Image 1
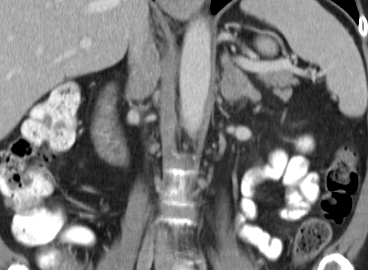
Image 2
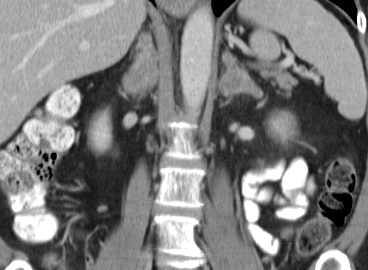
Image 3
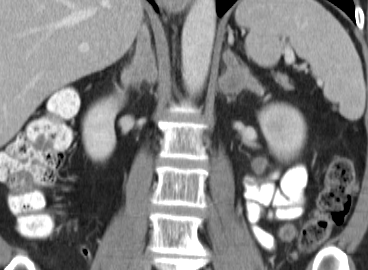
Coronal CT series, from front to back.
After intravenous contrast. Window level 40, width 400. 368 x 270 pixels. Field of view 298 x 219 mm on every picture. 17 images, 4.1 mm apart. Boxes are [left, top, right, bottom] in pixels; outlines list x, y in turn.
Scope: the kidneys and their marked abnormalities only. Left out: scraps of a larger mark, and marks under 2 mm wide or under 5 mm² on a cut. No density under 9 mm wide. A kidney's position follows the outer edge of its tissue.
Left kidney: first seen on image 2. Right kidney: first seen on image 2. No focal lesion is marked on images 1 to 3.
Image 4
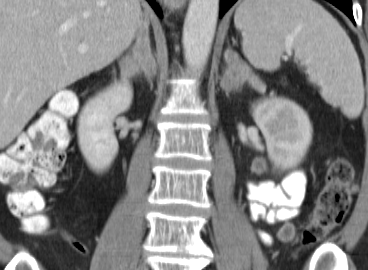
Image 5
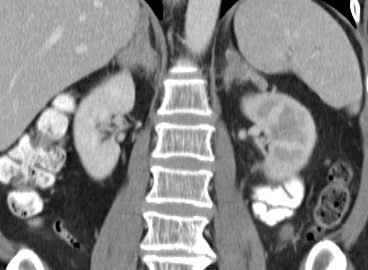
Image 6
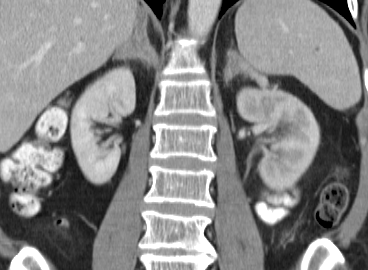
Image 5: right kidney [72, 72, 137, 182] and left kidney [239, 90, 318, 185]. The left kidney shows a focal lesion that goes on past image 6.
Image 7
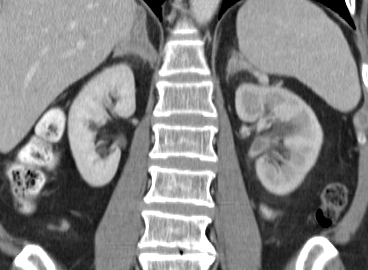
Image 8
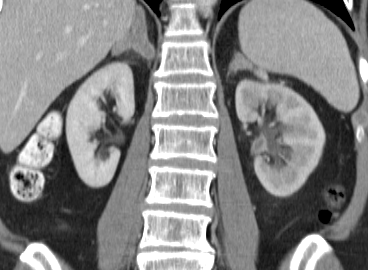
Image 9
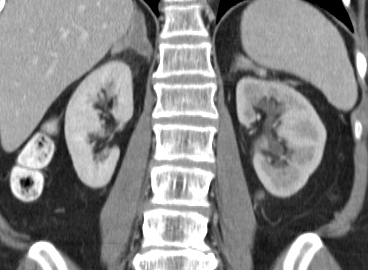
Image 7: right kidney [66, 62, 138, 189] and left kidney outline [244, 83, 259, 86, 278, 86, 287, 89, 298, 96, 311, 108, 320, 124, 323, 140, 320, 153, 315, 165, 305, 177, 302, 183, 295, 190, 287, 195, 274, 195, 266, 190, 257, 176, 256, 160, 263, 154, 267, 154, 272, 157, 275, 161, 277, 161, 279, 164, 280, 164, 283, 159, 287, 156, 287, 150, 284, 147, 284, 135, 288, 132, 291, 128, 286, 122, 274, 122, 265, 117, 262, 117, 253, 122, 242, 122, 236, 112, 235, 99, 237, 89]. 20 x 12 mm lesion in the left renal pelvis, seen from image 6 to 9; on image 7 it is at [248, 136, 269, 158]; average density 55 HU, lower than the kidney tissue beside it (about 85 HU).
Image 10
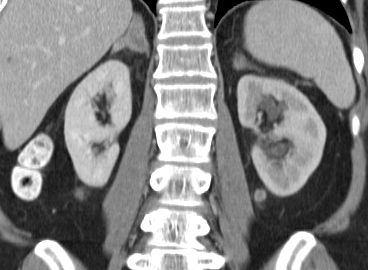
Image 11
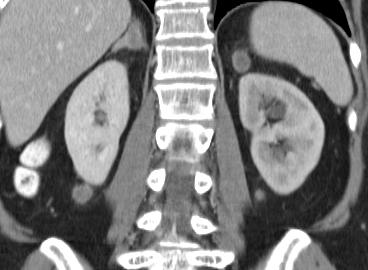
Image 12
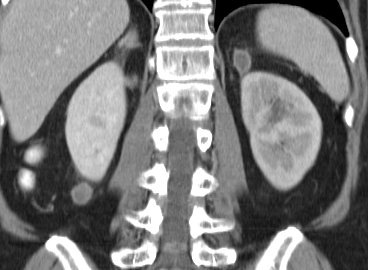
On image 12, right kidney [64, 60, 127, 182] and left kidney [239, 69, 324, 192].
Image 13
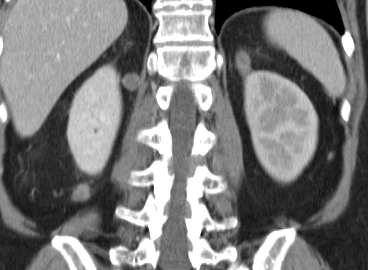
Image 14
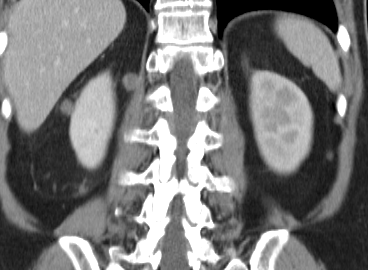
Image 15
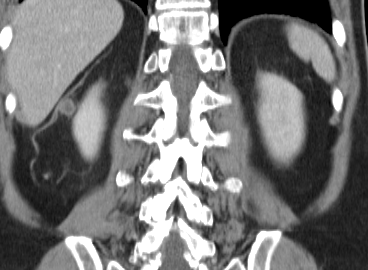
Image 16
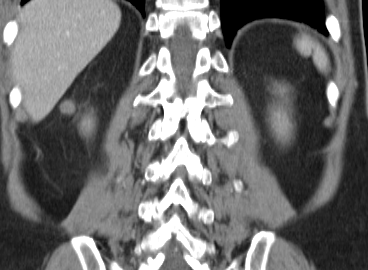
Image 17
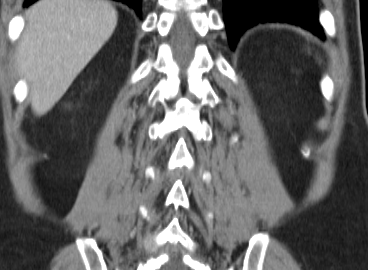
On image 14, right kidney [68, 74, 117, 170] and left kidney [248, 68, 316, 176]. Right renal focal lesion, seen on image 13, [93, 127, 98, 134]; smaller than 5 mm in this plane. The left kidney ends on image 16. Right kidney: last seen on image 16.
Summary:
The right kidney measures about 10.5 cm from pole to pole (tissue volume about 130 mL), with one marked focal lesion.
Left kidney: about 11 cm long, about 180 mL of kidney tissue, one marked focal lesion.